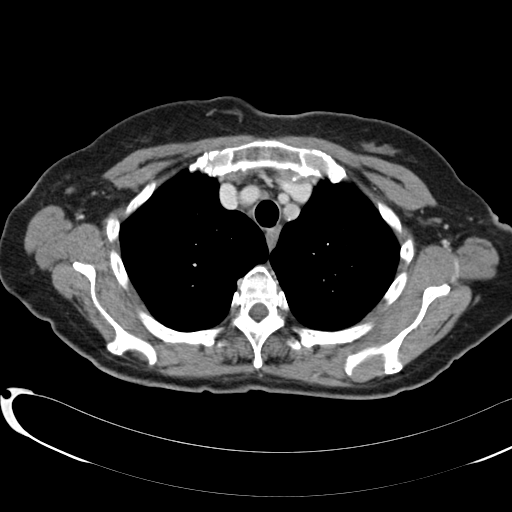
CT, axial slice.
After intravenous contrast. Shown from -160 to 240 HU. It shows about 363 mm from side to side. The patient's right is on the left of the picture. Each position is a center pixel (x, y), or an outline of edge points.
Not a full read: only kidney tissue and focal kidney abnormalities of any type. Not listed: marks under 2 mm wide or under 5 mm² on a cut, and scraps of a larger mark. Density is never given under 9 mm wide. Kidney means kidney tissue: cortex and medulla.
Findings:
The slice lies above the level of the kidneys, by roughly 21 cm; no kidney tissue is cut.